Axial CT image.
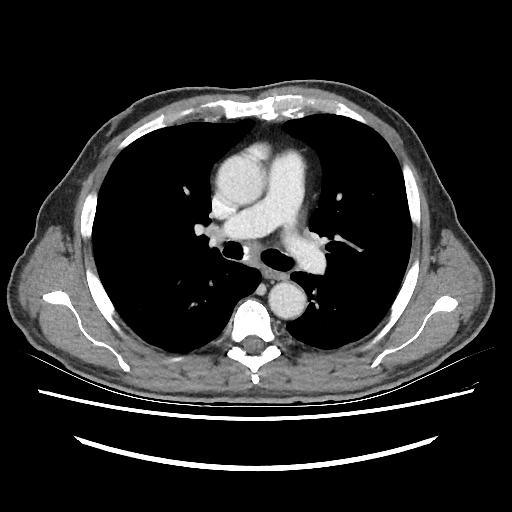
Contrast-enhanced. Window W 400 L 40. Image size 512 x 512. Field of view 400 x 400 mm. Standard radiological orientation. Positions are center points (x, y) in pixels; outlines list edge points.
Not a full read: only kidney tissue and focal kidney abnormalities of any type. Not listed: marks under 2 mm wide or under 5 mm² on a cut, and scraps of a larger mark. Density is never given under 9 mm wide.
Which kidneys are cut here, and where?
The slice lies above the level of the kidneys, by about 13 cm; no kidney tissue is cut.
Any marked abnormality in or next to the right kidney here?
No.
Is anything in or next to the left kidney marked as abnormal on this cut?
No.